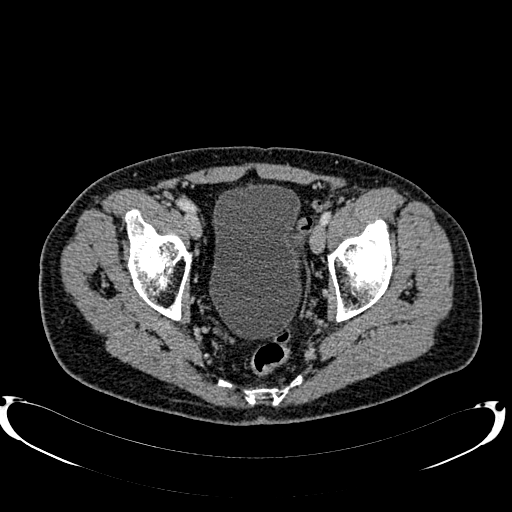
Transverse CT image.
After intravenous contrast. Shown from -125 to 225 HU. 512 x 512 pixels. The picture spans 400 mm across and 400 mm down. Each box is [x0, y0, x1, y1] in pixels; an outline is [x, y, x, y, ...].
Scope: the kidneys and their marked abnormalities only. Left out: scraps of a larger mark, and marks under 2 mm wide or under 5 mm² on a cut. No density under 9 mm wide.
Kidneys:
This slice is about 14 cm below the level of the kidneys and shows no kidney.